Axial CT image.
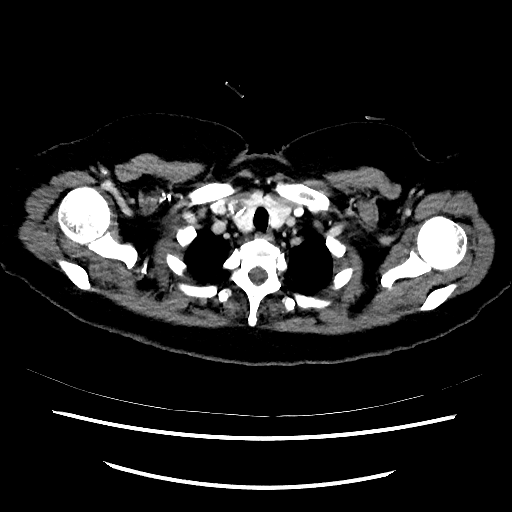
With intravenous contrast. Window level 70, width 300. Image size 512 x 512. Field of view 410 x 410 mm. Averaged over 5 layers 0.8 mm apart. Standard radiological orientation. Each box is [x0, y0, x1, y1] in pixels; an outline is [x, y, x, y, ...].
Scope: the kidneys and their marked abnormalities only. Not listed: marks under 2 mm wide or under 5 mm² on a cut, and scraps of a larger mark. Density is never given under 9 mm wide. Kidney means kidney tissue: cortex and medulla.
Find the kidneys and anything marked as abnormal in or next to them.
No kidney is on this slice, which lies about 24 cm above the level of the kidneys.